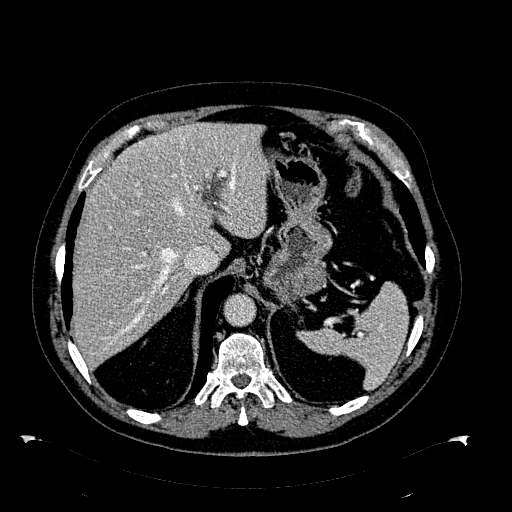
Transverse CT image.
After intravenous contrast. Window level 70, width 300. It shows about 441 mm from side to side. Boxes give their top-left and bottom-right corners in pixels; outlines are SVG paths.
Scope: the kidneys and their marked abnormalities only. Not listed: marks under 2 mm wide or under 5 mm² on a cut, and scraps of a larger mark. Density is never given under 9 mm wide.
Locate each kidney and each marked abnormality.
The slice lies above the level of the kidneys, by less than 3 cm; no kidney tissue is cut.